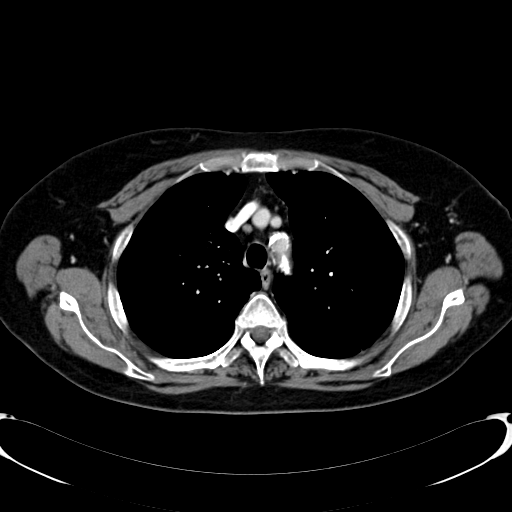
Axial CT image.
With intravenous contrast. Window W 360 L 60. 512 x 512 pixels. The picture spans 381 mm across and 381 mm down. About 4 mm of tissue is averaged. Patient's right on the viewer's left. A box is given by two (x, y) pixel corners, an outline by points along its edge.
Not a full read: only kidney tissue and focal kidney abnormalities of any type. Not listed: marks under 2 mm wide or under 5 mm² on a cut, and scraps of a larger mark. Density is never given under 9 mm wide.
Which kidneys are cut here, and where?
The slice lies above the level of the kidney, by about 20 cm; no kidney tissue is cut.
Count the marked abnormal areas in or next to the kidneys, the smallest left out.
None.